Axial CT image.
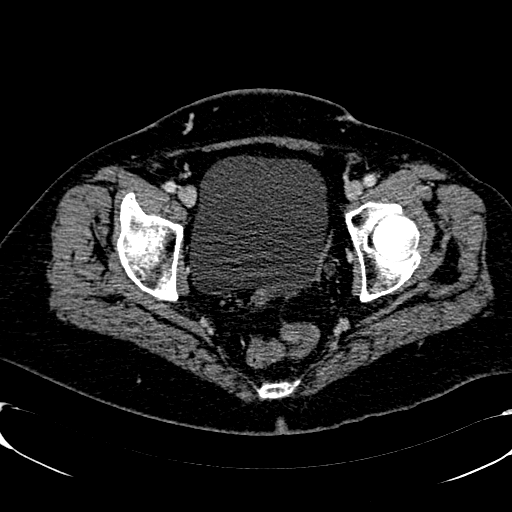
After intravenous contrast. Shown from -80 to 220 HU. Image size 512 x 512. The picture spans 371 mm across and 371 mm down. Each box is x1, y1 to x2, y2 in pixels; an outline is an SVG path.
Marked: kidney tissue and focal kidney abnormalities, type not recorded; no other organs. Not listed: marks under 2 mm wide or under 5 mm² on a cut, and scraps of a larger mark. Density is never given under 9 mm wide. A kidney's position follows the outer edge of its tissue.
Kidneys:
This slice is about 14 cm below the level of the kidneys and shows no kidney.